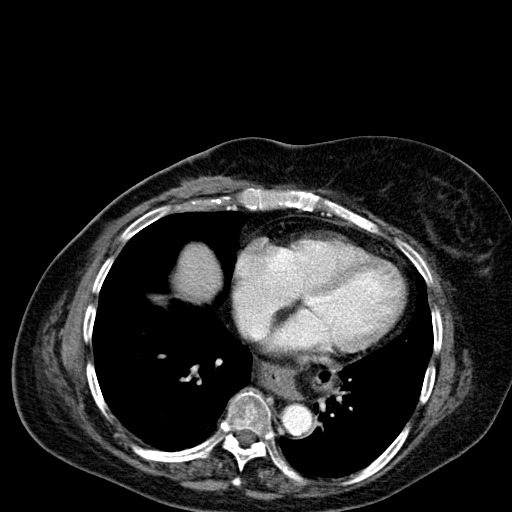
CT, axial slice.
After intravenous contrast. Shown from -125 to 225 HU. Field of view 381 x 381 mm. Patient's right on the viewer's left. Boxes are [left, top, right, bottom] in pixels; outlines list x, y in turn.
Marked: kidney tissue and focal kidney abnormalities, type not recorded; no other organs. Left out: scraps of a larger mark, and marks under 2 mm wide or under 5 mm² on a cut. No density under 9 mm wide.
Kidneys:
The slice lies above the level of the kidneys, by about 6 cm; no kidney tissue is cut.